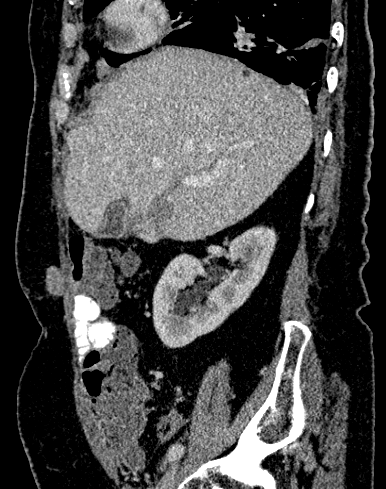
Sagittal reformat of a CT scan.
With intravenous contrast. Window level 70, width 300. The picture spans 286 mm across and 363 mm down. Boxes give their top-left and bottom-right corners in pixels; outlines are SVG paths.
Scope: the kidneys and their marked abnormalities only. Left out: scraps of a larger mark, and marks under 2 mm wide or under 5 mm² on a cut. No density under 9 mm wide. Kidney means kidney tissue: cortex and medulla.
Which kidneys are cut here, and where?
Right kidney tissue: outline M258 225H265L272 228L277 239L276 248L271 254L266 271L257 283L252 293L240 307L207 334L196 338L183 347L168 348L156 331L153 319V298L155 288L160 282L165 269L175 257L183 254L192 256L197 263V272L193 275L190 282L174 298L175 310L181 316H186L190 311L195 309L197 306L204 304L207 301L210 293L225 282L227 278L234 272L235 263L242 262L240 260L233 259L228 253L230 249V243L238 236Z.
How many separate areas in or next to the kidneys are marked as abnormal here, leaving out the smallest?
None.
The right kidney shows no marked focal lesion here.